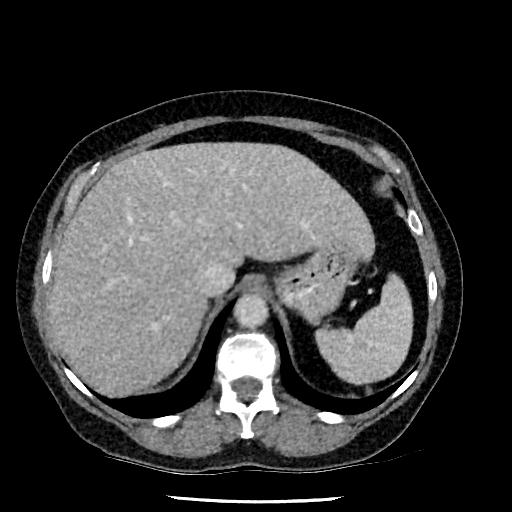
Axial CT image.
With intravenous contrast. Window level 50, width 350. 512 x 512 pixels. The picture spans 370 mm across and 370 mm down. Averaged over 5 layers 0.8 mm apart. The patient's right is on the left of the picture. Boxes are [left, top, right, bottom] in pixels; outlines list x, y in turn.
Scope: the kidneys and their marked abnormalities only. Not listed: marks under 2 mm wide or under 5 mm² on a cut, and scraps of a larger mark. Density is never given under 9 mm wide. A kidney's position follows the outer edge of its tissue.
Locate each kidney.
This slice is less than 3 cm above the level of the kidneys and shows no kidney.
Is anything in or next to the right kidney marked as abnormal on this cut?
No.
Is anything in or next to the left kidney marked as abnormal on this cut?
No.